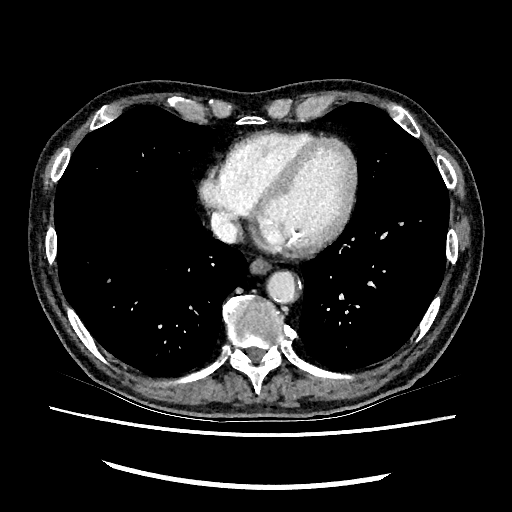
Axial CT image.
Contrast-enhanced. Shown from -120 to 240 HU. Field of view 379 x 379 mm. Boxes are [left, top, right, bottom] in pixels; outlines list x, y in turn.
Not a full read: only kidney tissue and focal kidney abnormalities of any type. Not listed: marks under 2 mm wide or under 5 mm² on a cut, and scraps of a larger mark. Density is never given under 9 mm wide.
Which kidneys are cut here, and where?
This slice is roughly 9 cm above the level of the kidneys and shows no kidney.
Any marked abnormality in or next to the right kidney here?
No.
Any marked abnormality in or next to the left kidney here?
No.